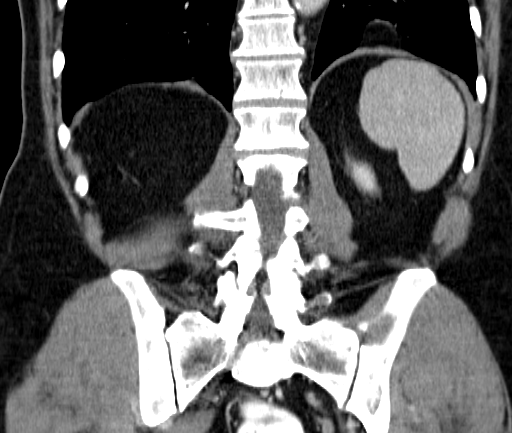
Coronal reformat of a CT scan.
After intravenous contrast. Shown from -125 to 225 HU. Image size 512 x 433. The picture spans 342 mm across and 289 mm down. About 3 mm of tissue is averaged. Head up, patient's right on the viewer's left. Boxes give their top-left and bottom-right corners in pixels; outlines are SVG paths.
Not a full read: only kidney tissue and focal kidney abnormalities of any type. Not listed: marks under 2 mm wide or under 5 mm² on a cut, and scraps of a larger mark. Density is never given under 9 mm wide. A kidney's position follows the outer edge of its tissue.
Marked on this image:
No right kidney on this image. Left kidney tissue: x1=350 y1=160 x2=379 y2=193.
No lesion is recorded in the left kidney on this cut.